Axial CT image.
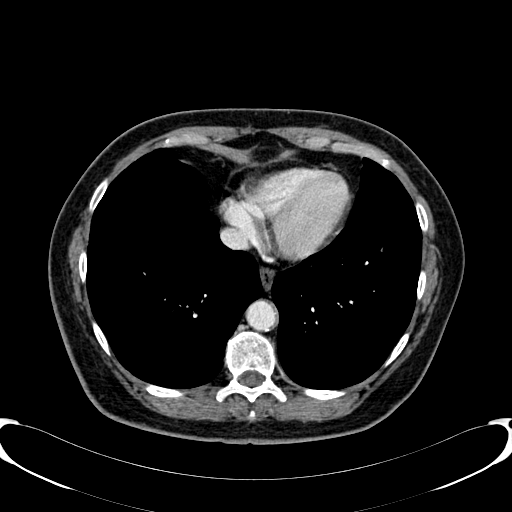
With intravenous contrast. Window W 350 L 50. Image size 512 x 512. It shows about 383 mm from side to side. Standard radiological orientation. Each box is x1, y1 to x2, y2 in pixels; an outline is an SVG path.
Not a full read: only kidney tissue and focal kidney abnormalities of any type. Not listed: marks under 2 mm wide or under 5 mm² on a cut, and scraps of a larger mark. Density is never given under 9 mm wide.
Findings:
No kidney is on this slice, which lies roughly 7 cm above the level of the kidneys.